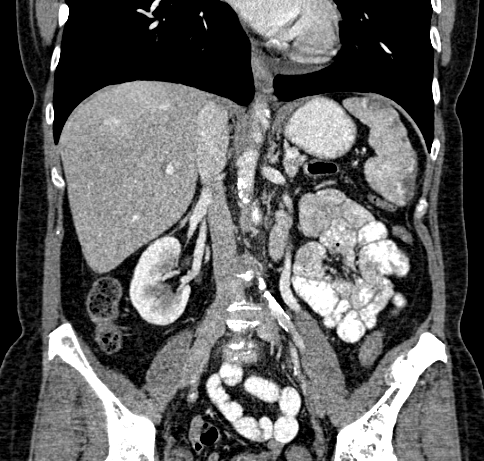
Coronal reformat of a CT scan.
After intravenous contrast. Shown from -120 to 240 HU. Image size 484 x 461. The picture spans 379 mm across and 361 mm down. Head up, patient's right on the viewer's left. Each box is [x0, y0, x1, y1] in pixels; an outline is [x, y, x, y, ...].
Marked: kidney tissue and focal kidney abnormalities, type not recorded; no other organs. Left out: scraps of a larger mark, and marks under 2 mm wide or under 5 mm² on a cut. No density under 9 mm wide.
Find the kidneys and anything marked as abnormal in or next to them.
Right kidney tissue: outline [166, 237, 172, 237, 177, 240, 179, 243, 179, 249, 176, 258, 173, 260, 169, 268, 170, 272, 164, 273, 159, 278, 158, 282, 154, 287, 156, 297, 159, 299, 170, 298, 176, 290, 185, 286, 189, 288, 189, 297, 184, 310, 177, 319, 170, 324, 158, 325, 145, 320, 139, 314, 131, 298, 131, 286, 136, 273, 136, 267, 141, 256, 148, 248]. No left kidney on this image.
No focal abnormality is marked in the right kidney on this image.